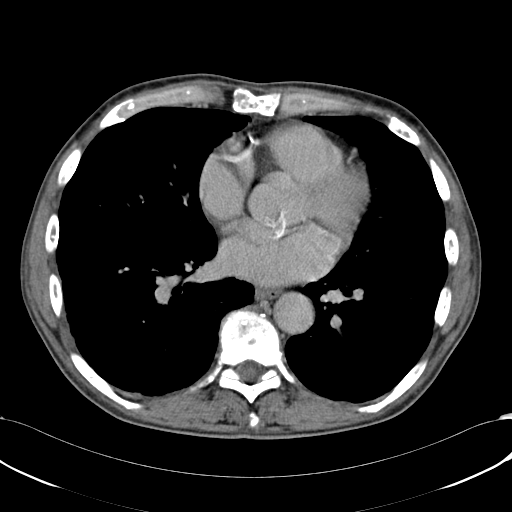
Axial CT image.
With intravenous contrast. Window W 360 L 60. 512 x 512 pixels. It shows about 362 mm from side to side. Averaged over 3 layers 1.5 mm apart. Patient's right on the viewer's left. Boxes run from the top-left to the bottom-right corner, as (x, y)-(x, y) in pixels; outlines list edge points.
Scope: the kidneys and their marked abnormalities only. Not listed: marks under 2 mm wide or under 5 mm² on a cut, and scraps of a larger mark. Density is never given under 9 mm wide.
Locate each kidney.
The slice lies above the level of the kidneys, by about 10 cm; no kidney tissue is cut.
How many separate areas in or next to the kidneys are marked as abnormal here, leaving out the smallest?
None.